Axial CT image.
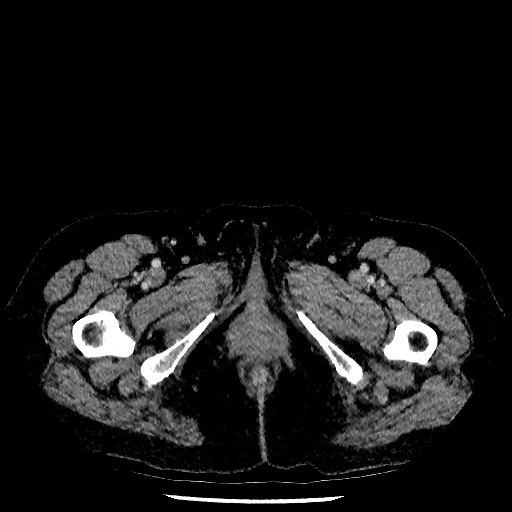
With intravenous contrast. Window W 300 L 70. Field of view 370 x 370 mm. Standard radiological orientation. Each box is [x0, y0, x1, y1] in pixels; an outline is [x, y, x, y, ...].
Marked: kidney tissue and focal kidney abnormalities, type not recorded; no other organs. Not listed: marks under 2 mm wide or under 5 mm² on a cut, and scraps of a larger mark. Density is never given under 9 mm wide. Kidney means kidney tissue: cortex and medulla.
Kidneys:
The slice lies below the level of the kidneys, by roughly 20 cm; no kidney tissue is cut.